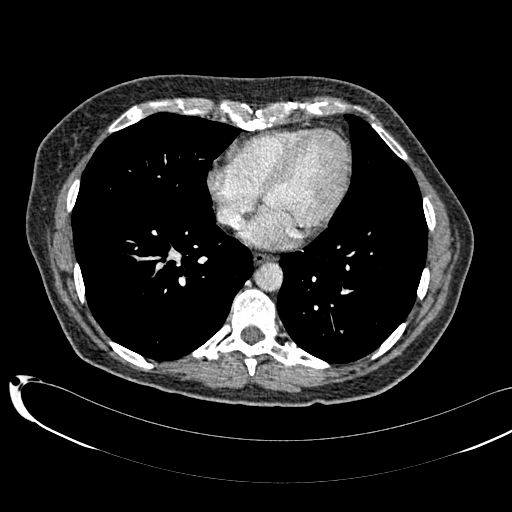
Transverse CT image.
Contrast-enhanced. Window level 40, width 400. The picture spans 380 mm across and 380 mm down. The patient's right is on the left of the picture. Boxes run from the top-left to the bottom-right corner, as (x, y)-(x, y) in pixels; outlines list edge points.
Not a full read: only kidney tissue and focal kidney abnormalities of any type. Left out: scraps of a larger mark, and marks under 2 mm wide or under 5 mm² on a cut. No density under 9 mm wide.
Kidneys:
This slice is roughly 8 cm above the level of the kidneys and shows no kidney.